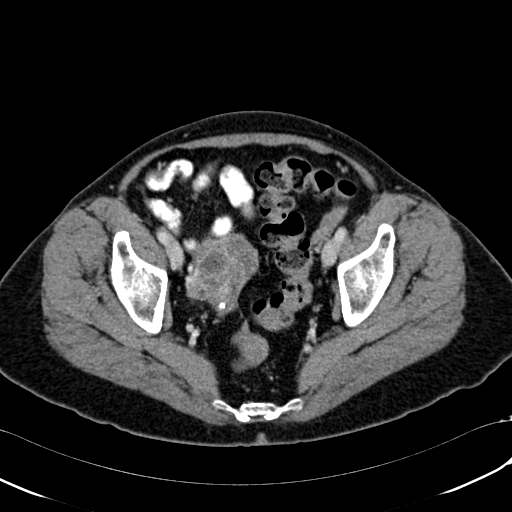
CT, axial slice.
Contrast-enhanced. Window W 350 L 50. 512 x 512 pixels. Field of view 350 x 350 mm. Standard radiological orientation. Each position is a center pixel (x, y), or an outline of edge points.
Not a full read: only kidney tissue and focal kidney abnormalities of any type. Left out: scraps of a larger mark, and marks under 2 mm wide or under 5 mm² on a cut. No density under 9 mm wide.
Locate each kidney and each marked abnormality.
This slice is about 12 cm below the level of the kidneys and shows no kidney.